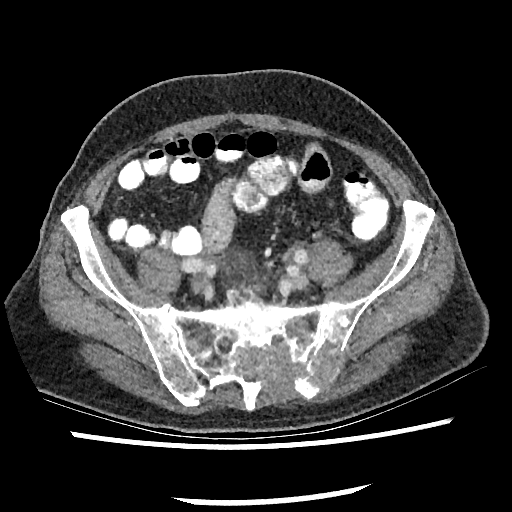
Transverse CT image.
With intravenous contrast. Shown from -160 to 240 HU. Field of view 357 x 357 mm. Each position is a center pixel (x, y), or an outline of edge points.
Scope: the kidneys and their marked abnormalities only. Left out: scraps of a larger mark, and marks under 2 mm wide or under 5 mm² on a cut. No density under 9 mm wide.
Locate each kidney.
No kidney is on this slice, which lies roughly 3 cm below the level of the kidneys.
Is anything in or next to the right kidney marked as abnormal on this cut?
No.
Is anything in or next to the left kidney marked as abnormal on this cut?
No.